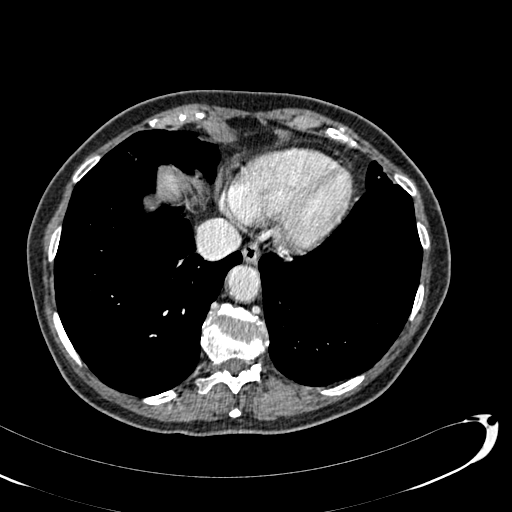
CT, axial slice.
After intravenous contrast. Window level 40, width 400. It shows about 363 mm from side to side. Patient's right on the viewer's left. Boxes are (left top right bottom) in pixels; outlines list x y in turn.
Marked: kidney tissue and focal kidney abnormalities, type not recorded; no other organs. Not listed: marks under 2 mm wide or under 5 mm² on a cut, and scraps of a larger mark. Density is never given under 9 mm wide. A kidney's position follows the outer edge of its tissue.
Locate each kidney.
The slice lies above the level of the kidneys, by roughly 5 cm; no kidney tissue is cut.
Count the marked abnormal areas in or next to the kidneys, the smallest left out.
None.